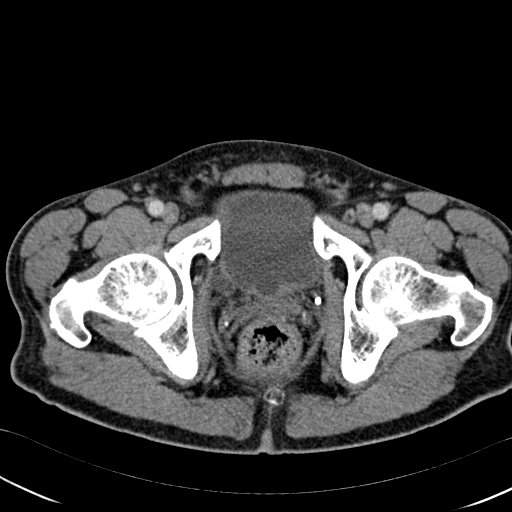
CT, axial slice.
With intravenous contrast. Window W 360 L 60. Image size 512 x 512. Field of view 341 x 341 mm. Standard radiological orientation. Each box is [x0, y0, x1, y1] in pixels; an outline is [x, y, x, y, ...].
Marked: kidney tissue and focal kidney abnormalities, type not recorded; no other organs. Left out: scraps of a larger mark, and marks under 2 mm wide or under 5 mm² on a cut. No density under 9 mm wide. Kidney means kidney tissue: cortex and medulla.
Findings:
No kidney is on this slice, which lies about 19 cm below the level of the kidneys.